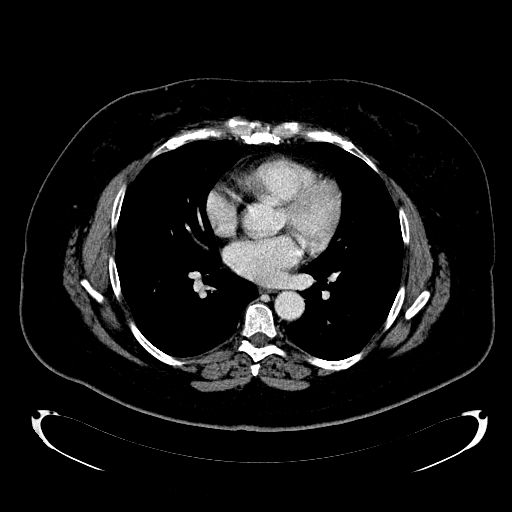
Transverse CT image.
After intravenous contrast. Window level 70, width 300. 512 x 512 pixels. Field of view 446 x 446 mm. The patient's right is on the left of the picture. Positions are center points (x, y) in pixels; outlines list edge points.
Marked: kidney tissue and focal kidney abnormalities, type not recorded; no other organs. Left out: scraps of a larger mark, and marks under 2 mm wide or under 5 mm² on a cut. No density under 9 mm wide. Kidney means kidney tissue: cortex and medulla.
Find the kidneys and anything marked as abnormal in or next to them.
This slice is about 13 cm above the level of the kidneys and shows no kidney.